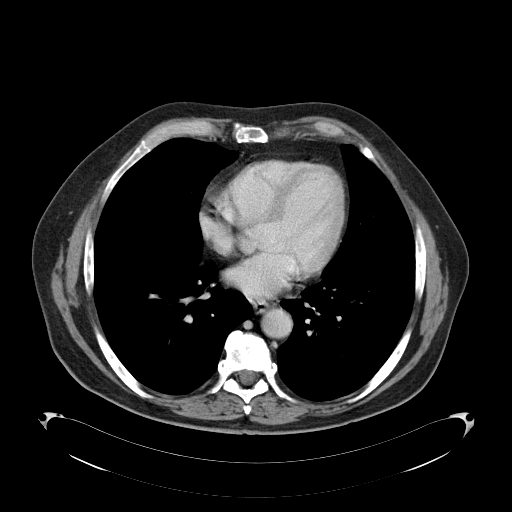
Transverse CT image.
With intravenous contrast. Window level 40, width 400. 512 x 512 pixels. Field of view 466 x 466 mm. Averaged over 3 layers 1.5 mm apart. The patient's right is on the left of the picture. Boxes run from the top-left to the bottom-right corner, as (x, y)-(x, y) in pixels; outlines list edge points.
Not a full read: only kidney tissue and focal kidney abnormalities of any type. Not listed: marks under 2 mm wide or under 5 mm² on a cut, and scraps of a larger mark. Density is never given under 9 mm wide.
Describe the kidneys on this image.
This slice is roughly 14 cm above the level of the kidneys and shows no kidney.